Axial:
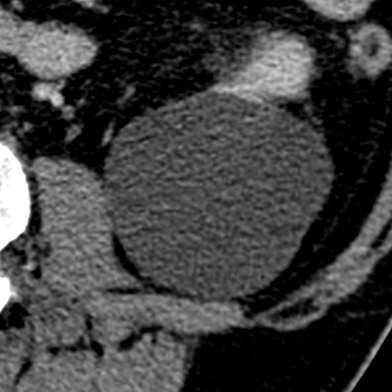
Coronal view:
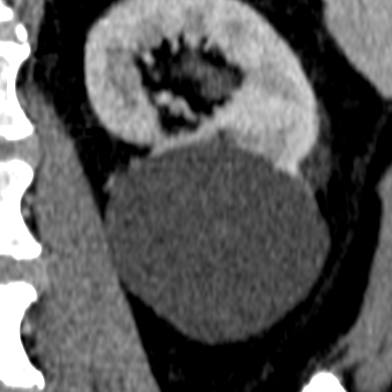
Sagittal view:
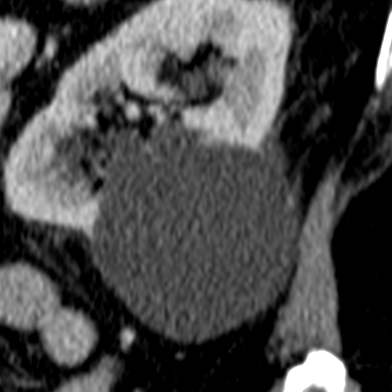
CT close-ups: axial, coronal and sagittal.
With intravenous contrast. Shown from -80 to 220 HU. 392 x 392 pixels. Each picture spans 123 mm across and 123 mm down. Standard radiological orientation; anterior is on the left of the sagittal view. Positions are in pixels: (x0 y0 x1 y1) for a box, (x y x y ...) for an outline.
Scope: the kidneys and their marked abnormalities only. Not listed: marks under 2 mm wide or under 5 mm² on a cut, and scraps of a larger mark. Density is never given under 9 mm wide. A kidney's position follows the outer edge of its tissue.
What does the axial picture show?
Left kidney tissue: outline (270 37 278 37 289 40 292 43 297 43 303 49 308 59 308 82 302 93 285 100 287 114 282 114 259 101 254 101 243 96 233 96 229 93 200 92 202 86 214 80 238 74 242 68 242 62 245 59 248 48 259 40).
7.3 x 6.5 cm lesion of the left kidney, outline (201 93 230 93 234 96 244 96 255 101 260 101 299 122 304 122 316 128 327 144 332 155 332 160 335 163 335 174 332 178 327 198 319 206 311 225 306 230 301 240 298 254 274 281 242 297 187 295 182 292 174 292 166 289 144 278 133 261 126 255 112 227 110 211 107 206 107 191 104 187 104 164 107 160 110 147 123 131 123 128 148 109 166 109); average density 10 HU, close to water in density.
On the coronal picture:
Left kidney tissue: outline (117 0 239 0 250 9 262 15 274 31 289 45 297 57 310 90 316 128 316 143 300 160 300 175 296 177 290 176 280 171 266 158 251 149 243 148 233 142 183 143 176 148 167 148 160 153 151 153 150 145 145 143 128 143 120 134 111 129 93 107 91 101 86 83 86 43 93 27 108 13).
The left kidney has a lesion of 7.8 x 6.7 cm, outline (210 142 236 142 245 148 251 148 269 159 281 171 287 172 292 176 297 176 300 173 299 159 315 144 325 143 329 146 330 151 330 170 317 195 317 203 324 217 330 250 317 282 281 320 260 334 251 335 244 340 237 340 233 344 194 344 169 325 150 307 146 306 113 271 104 220 107 193 114 185 115 178 135 158 146 157 151 153 160 152 165 148 174 148 181 143).
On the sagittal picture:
Left kidney tissue: outline (155 0 279 0 289 12 291 16 290 46 284 69 284 84 279 107 271 123 268 132 268 142 263 151 251 153 237 144 232 143 196 143 192 138 192 132 184 125 176 123 186 112 210 108 221 83 234 65 225 52 216 44 204 43 194 48 184 48 165 56 158 79 148 89 128 91 121 86 113 86 106 91 101 91 64 137 63 142 59 146 60 164 82 182 87 189 101 193 101 199 96 208 93 233 88 236 76 230 66 229 60 225 41 224 27 218 16 208 9 206 4 190 4 164 18 137 45 108 58 86 74 66 80 54 96 46 129 15).
- 7.3 x 7.0 cm lesion of the left kidney, outline (166 124 185 125 192 131 192 137 197 143 235 143 252 153 261 152 270 140 275 140 278 145 278 152 275 155 283 162 287 174 294 181 302 184 297 206 297 257 295 260 295 269 282 294 256 320 250 321 216 339 208 340 203 344 179 344 174 340 166 339 162 335 155 334 131 315 98 275 90 248 96 207 101 198 101 188 107 174 108 160 112 155 108 145 114 136 123 129 133 130 141 138 148 138 152 130 158 129).
The lesion at (102 91 337 299) (axial), (102 140 332 346) (coronal) and (88 122 304 346) (sagittal) is one and the same: left kidney, 73 x 67 x 69 mm (transverse x AP x craniocaudal).